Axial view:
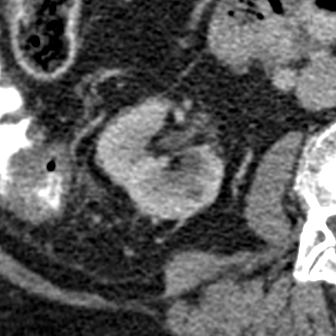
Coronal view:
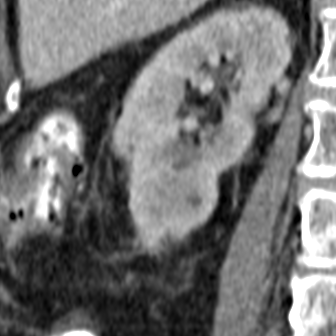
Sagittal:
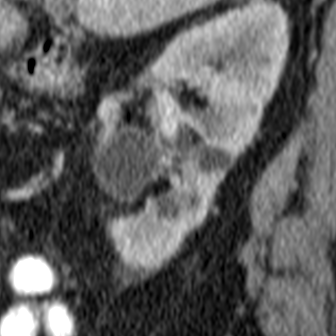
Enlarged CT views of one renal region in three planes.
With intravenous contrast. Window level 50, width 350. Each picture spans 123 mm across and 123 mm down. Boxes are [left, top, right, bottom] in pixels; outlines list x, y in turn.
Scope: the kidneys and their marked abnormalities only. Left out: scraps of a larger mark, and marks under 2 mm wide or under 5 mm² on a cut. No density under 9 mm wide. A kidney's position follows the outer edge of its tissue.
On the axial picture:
The right renal parenchyma is at [94, 96, 225, 223].
- The right kidney has a focal lesion of 6 x 4 mm, posteromedial part, at [184, 187, 205, 202].
- Focal lesion of the right kidney, at [190, 161, 202, 176]; seen only at its margin on this cut.
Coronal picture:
Right kidney tissue: outline [249, 5, 257, 5, 262, 9, 273, 9, 281, 16, 288, 27, 285, 43, 292, 47, 292, 58, 282, 79, 268, 94, 253, 118, 249, 131, 246, 152, 241, 163, 229, 176, 221, 178, 217, 183, 220, 187, 220, 192, 210, 216, 191, 234, 167, 235, 160, 241, 160, 250, 157, 252, 150, 252, 143, 246, 140, 234, 136, 228, 130, 204, 125, 162, 118, 151, 118, 121, 126, 98, 136, 77, 147, 62, 153, 58, 157, 51, 162, 49, 175, 34, 189, 26, 196, 25, 202, 18, 208, 17, 216, 10, 242, 9].
- 11 x 5 mm focal lesion of the right kidney, lower pole, at [158, 232, 193, 249].
- Right renal focal lesion, at [186, 193, 204, 210]; under 5 mm on this cut.
- The right kidney has a focal lesion of 6 x 5 mm, medial upper pole, at [283, 29, 303, 48].
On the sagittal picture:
Right kidney tissue: outline [250, 0, 278, 2, 288, 19, 288, 55, 279, 74, 277, 85, 262, 109, 259, 123, 245, 150, 235, 161, 231, 160, 230, 154, 226, 149, 213, 148, 207, 144, 202, 144, 198, 147, 196, 150, 198, 154, 198, 162, 203, 172, 216, 173, 222, 169, 229, 170, 227, 178, 218, 185, 218, 193, 212, 203, 211, 213, 200, 227, 182, 243, 177, 253, 166, 263, 162, 263, 157, 268, 149, 271, 137, 271, 125, 264, 119, 255, 112, 239, 112, 223, 120, 215, 128, 214, 141, 207, 145, 203, 146, 198, 152, 193, 158, 192, 171, 183, 174, 172, 189, 147, 202, 121, 205, 111, 202, 95, 198, 86, 195, 83, 190, 83, 177, 87, 170, 87, 158, 80, 155, 77, 156, 59, 166, 45, 182, 30, 189, 26, 197, 25, 203, 18, 220, 14, 224, 10, 233, 8, 240, 2].
- The right kidney has a focal lesion of 9 x 8 mm, at [155, 195, 179, 220].
- The right kidney has a focal lesion of 6 x 4 mm, at [188, 192, 202, 211].
- The right kidney has a focal lesion of 14 x 12 mm, interpolar region, at [194, 142, 233, 175].
The focal lesion at [184, 187, 205, 202] (axial), [186, 193, 204, 210] (coronal) and [188, 192, 202, 211] (sagittal) is one and the same: right kidney, posteromedial part, at the junction of the lower pole and interpolar region, transverse 6 mm, AP 4 mm, craniocaudal 5 mm.